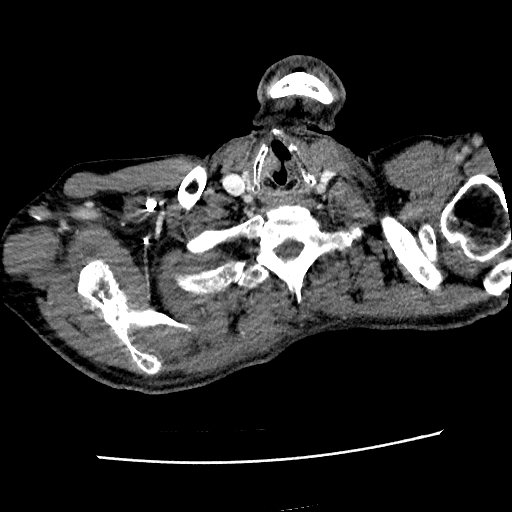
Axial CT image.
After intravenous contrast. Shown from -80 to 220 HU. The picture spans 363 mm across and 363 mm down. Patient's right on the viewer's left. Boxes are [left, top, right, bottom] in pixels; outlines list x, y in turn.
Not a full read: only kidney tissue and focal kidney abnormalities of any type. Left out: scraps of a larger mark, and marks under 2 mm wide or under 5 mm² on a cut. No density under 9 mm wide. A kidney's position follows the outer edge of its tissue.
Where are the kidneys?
No kidney is on this slice, which lies roughly 23 cm above the level of the kidneys.
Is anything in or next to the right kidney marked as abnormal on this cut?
No.
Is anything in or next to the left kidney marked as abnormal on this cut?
No.